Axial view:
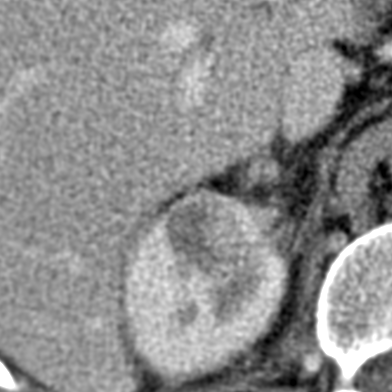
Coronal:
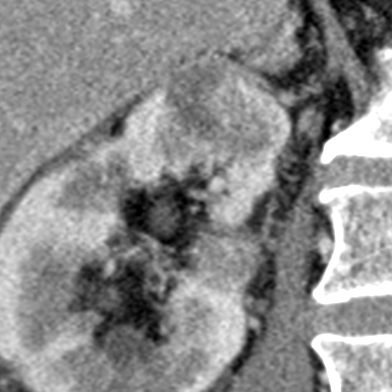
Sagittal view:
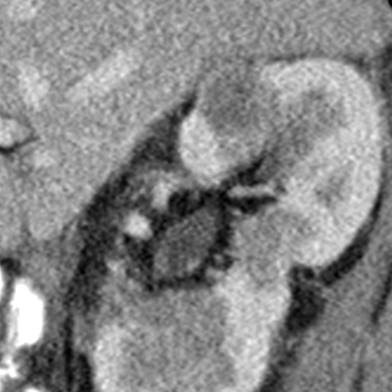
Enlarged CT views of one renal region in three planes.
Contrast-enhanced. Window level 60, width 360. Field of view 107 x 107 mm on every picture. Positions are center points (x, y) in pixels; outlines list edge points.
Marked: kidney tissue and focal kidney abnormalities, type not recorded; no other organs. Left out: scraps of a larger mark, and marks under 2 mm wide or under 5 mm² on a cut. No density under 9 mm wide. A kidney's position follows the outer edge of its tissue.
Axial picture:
Right kidney tissue: outline (192, 192) (219, 192) (252, 202) (260, 221) (269, 233) (269, 240) (276, 258) (282, 260) (285, 282) (281, 284) (278, 307) (273, 319) (247, 350) (229, 362) (216, 367) (174, 371) (154, 366) (139, 346) (132, 330) (132, 317) (127, 302) (127, 287) (132, 275) (134, 254) (139, 238) (149, 234) (163, 216) (167, 217) (167, 229) (170, 238) (184, 250) (197, 253) (209, 243) (208, 216) (212, 210) (201, 200) (190, 199) (189, 194); the slice crosses its upper pole.
- Focal abnormality of the right kidney, anterior part, 1.5 x 1.3 cm, outline (184, 200) (202, 200) (212, 208) (208, 218) (208, 240) (210, 243) (199, 253) (182, 250) (171, 241) (168, 234) (167, 219) (177, 205); attenuation near 40 HU, lower than the kidney tissue beside it (about 105 HU).
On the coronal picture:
Right kidney tissue: in three parts, outline (218, 63) (237, 65) (253, 79) (262, 91) (277, 101) (290, 119) (290, 133) (283, 147) (279, 175) (249, 210) (244, 219) (245, 234) (249, 239) (255, 238) (255, 251) (251, 252) (241, 243) (234, 235) (232, 228) (210, 220) (211, 215) (217, 213) (218, 203) (232, 196) (227, 180) (222, 175) (212, 175) (204, 171) (174, 171) (161, 176) (154, 188) (135, 198) (120, 211) (101, 248) (76, 270) (76, 301) (84, 312) (96, 342) (85, 344) (56, 371) (57, 373) (71, 378) (72, 391) (35, 391) (0, 357) (0, 235) (8, 228) (18, 206) (58, 161) (93, 152) (99, 146) (119, 137) (134, 112) (153, 95) (162, 83) (167, 84) (167, 99) (172, 105) (174, 115) (180, 124) (186, 129) (195, 130) (205, 135) (208, 134) (219, 122) (219, 118) (203, 96) (225, 76) (224, 73) (217, 68), center (135, 349) and outline (193, 270) (198, 272) (204, 282) (212, 286) (224, 286) (233, 281) (243, 281) (246, 283) (248, 293) (243, 348) (230, 359) (217, 384) (206, 391) (183, 391) (191, 378) (210, 362) (211, 356) (195, 342) (202, 334) (202, 332) (198, 329) (171, 332) (167, 328) (169, 299) (175, 293) (182, 279) (partly outside the picture).
Focal abnormality of the right kidney, outline (194, 329) (203, 331) (196, 340) (203, 349) (211, 354) (211, 361) (206, 368) (192, 378) (183, 391) (71, 391) (70, 378) (59, 375) (55, 370) (86, 343) (97, 345) (117, 358) (148, 358) (164, 352) (172, 342) (171, 335) (173, 333); cut off by the picture's edge.
The right kidney has a focal abnormality of 2.0 x 1.7 cm, upper pole, outline (195, 63) (211, 65) (223, 70) (225, 73) (225, 78) (204, 96) (207, 103) (217, 112) (220, 118) (219, 124) (208, 136) (182, 128) (174, 118) (173, 109) (167, 102) (166, 89) (172, 77).
1.9 x 1.5 cm focal abnormality of the right kidney, medial interpolar region, outline (209, 225) (217, 226) (219, 234) (237, 240) (251, 253) (255, 262) (253, 273) (248, 278) (222, 287) (210, 286) (200, 279) (196, 260) (188, 251) (193, 242) (202, 236) (198, 228).
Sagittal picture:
Right kidney tissue: in three parts, outline (144, 308) (148, 311) (150, 319) (143, 327) (134, 329) (132, 333) (139, 339) (151, 340) (155, 344) (141, 361) (120, 367) (136, 377) (137, 391) (98, 391) (94, 385) (93, 350) (93, 340) (97, 330) (109, 320) (117, 319) (133, 310), outline (308, 57) (331, 58) (360, 75) (382, 110) (385, 123) (382, 138) (381, 184) (375, 203) (363, 217) (353, 234) (328, 263) (293, 269) (271, 254) (273, 244) (269, 237) (275, 220) (294, 218) (298, 215) (294, 212) (272, 210) (272, 206) (280, 199) (288, 181) (283, 170) (270, 161) (254, 161) (239, 171) (194, 170) (180, 160) (180, 131) (191, 116) (197, 97) (203, 99) (202, 114) (215, 129) (242, 127) (245, 123) (244, 113) (246, 110) (245, 104) (248, 100) (247, 94) (255, 79) (255, 76) (247, 66) (252, 63) (292, 63) and outline (234, 266) (253, 274) (285, 272) (293, 293) (286, 310) (270, 334) (267, 368) (259, 391) (223, 391) (231, 383) (239, 363) (226, 353) (228, 335) (224, 329) (226, 312) (224, 301) (210, 291) (partly outside the picture).
Right renal focal abnormality, outline (190, 290) (206, 290) (224, 298) (227, 309) (224, 317) (224, 327) (228, 332) (226, 351) (239, 360) (238, 370) (231, 385) (223, 391) (136, 391) (135, 378) (118, 366) (141, 360) (154, 344) (151, 341) (136, 339) (131, 331) (135, 328) (142, 328) (146, 324) (151, 318) (150, 308) (152, 306) (178, 298); partly outside the picture.
1.9 x 1.6 cm focal abnormality of the right kidney, anterior upper pole, outline (234, 66) (247, 68) (256, 75) (246, 104) (245, 126) (242, 128) (216, 130) (211, 127) (201, 114) (204, 99) (199, 90) (209, 78).
Focal abnormality of the right kidney, interpolar region, 2.2 x 1.9 cm, outline (267, 211) (293, 211) (299, 214) (293, 219) (276, 221) (270, 236) (274, 243) (272, 253) (284, 262) (289, 270) (271, 275) (249, 274) (236, 265) (234, 258) (229, 253) (232, 243) (232, 228) (249, 215).
Axial center (189, 226), coronal center (195, 99) and sagittal center (227, 98) show the same focal abnormality: right kidney, anterior upper pole, 16 mm wide, 16 mm deep and 20 mm tall on these cuts.